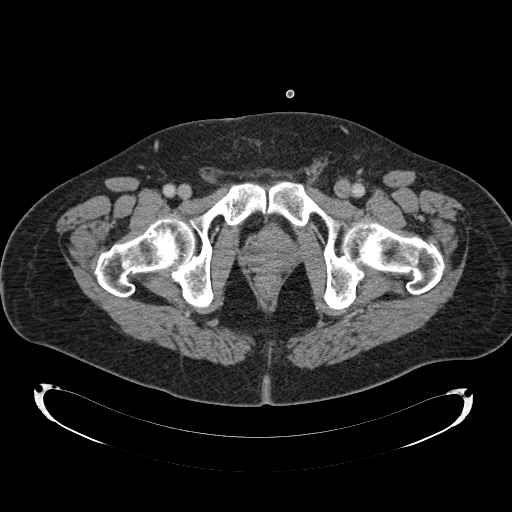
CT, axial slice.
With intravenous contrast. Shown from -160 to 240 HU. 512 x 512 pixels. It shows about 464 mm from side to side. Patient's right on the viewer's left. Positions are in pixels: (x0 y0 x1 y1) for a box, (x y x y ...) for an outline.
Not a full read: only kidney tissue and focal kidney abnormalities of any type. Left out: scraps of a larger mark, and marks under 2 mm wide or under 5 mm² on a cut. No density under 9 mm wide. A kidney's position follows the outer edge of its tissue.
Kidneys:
This slice is roughly 21 cm below the level of the kidneys and shows no kidney.